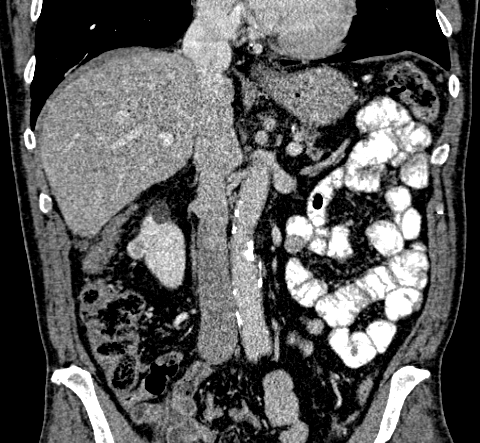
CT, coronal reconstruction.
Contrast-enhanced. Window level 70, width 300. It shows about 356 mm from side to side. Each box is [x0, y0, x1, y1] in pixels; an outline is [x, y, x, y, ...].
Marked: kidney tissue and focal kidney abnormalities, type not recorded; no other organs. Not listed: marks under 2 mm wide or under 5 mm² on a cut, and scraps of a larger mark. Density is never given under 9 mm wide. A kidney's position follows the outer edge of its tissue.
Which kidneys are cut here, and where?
Right kidney tissue: outline [148, 214, 159, 224, 165, 223, 168, 219, 171, 219, 175, 225, 183, 232, 185, 241, 184, 257, 186, 263, 186, 272, 183, 277, 182, 285, 176, 289, 170, 289, 160, 282, 158, 277, 147, 264, 147, 259, 145, 257, 139, 260, 132, 259, 132, 253, 137, 256, 140, 254, 142, 248, 139, 245, 134, 246, 131, 252, 128, 250, 131, 241, 145, 228, 145, 226, 142, 221]. The left kidney is not seen on this cut.
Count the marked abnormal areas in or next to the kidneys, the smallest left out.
Two.
- Lesion of the right kidney, lateral part, 9 by 7 mm, at [131, 244, 143, 257].
- Lesion of the right kidney, 18 by 16 mm, at [149, 199, 172, 225]; mean about 10 HU, hypodense to the adjacent parenchyma (140 HU).